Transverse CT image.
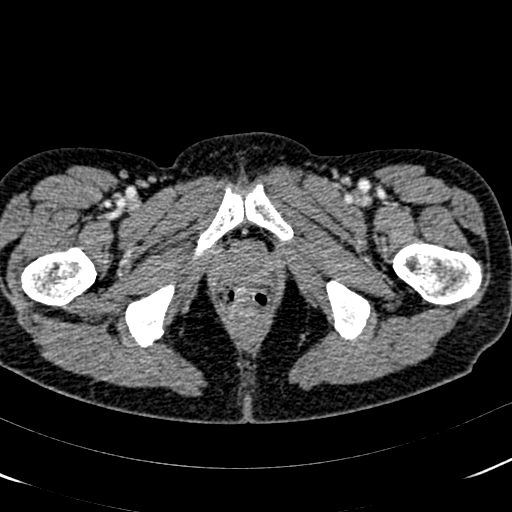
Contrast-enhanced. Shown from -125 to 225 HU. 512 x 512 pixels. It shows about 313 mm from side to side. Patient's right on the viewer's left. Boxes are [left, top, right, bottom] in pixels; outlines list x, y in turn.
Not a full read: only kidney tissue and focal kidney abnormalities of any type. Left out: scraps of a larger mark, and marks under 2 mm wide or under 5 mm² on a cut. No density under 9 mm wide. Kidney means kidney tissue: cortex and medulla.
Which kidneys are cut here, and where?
This slice is roughly 21 cm below the level of the kidneys and shows no kidney.
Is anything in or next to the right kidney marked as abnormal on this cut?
No.
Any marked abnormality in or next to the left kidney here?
No.